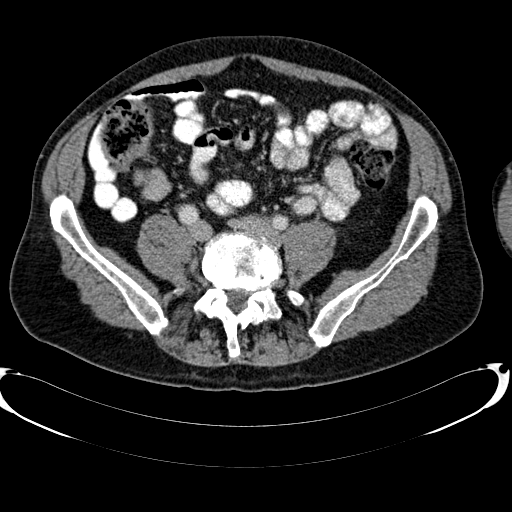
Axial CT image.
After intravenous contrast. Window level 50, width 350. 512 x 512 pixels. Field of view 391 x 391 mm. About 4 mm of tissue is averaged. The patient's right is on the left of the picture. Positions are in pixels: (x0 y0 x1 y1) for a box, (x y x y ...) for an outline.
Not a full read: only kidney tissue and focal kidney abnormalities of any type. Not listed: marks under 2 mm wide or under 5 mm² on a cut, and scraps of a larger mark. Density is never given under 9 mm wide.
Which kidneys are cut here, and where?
This slice is about 3 cm below the level of the kidneys and shows no kidney.
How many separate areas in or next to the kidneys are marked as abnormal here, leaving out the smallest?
None.